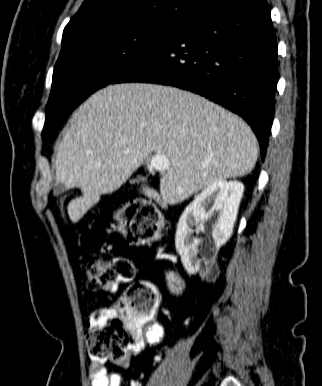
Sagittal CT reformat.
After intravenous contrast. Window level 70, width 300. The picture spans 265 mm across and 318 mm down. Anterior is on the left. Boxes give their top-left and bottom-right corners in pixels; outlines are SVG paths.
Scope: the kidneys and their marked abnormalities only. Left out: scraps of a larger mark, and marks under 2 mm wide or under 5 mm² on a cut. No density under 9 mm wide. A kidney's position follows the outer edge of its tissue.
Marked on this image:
The right renal parenchyma is at x1=174 y1=178 x2=246 y2=277.
The right kidney shows no marked lesion here.